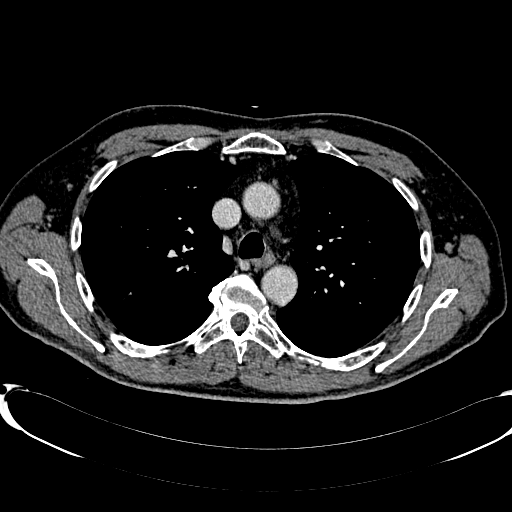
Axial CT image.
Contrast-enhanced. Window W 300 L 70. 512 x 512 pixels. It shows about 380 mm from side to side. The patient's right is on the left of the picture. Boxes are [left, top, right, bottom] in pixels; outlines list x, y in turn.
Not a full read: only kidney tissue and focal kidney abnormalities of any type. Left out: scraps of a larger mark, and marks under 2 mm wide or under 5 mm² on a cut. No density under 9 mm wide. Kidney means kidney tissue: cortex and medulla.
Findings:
This slice is roughly 23 cm above the level of the kidney and shows no kidney.